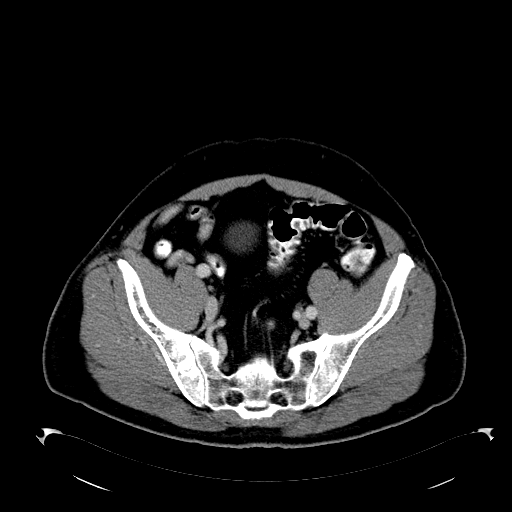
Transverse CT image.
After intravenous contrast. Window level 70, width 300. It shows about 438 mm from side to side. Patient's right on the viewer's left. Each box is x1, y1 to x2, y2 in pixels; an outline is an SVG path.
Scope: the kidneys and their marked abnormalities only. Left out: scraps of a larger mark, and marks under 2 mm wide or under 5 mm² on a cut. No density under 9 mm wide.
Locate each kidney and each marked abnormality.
No kidney is on this slice, which lies roughly 9 cm below the level of the kidneys.